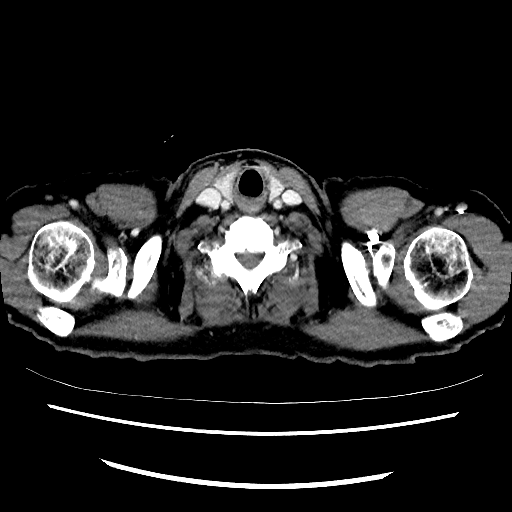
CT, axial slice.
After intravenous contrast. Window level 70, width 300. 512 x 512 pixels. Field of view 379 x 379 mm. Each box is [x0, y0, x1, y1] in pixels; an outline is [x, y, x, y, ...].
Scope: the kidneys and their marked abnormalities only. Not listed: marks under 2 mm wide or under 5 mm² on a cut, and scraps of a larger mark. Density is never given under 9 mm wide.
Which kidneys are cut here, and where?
The slice lies above the level of the kidneys, by about 30 cm; no kidney tissue is cut.
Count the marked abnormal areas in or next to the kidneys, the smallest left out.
None.